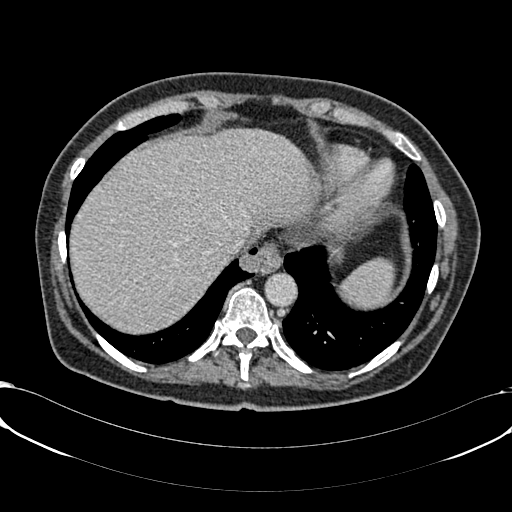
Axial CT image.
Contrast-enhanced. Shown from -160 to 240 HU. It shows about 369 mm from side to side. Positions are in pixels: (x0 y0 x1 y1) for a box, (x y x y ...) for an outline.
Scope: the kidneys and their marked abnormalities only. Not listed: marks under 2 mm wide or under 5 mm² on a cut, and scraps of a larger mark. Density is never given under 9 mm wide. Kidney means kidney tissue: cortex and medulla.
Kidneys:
The slice lies above the level of the kidneys, by roughly 5 cm; no kidney tissue is cut.